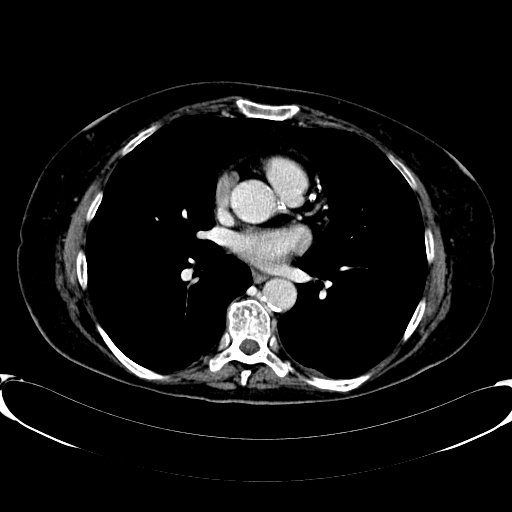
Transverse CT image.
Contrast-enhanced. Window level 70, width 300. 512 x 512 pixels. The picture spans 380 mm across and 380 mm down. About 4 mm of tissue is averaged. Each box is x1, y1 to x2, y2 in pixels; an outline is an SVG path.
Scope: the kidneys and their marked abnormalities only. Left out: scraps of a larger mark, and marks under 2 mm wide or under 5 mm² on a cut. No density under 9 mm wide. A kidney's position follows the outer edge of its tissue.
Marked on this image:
No kidney is on this slice, which lies about 15 cm above the level of the kidney.